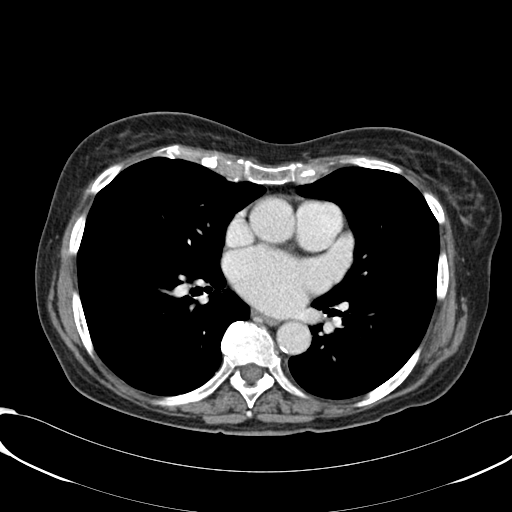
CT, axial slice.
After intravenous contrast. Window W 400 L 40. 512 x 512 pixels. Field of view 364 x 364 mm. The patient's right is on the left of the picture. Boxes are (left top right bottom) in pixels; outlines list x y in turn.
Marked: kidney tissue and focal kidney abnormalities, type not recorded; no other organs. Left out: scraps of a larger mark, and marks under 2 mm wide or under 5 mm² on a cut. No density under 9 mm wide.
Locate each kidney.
No kidney is on this slice, which lies about 15 cm above the level of the kidneys.
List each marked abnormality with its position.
None.